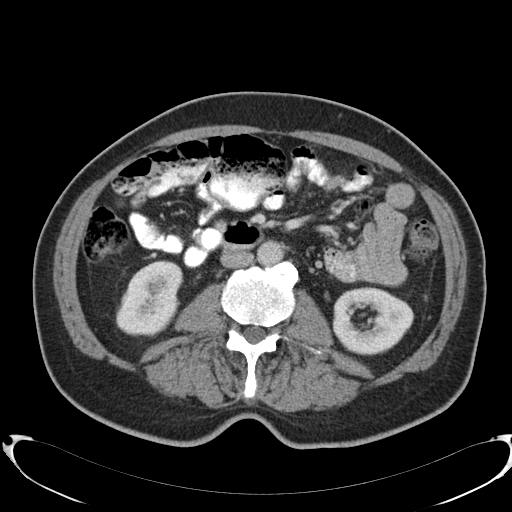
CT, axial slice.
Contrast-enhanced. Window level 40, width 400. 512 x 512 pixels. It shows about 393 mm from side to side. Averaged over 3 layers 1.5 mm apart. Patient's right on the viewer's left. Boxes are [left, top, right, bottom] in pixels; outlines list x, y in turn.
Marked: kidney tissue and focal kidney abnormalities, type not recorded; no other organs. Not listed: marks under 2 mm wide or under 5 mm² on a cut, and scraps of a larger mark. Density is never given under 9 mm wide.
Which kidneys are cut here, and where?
Right kidney tissue: outline [158, 261, 168, 261, 169, 263, 176, 264, 182, 272, 182, 281, 176, 293, 177, 306, 175, 314, 173, 315, 167, 326, 163, 330, 157, 332, 154, 335, 129, 334, 128, 332, 122, 330, 119, 324, 117, 323, 117, 314, 119, 313, 122, 300, 124, 299, 126, 292, 128, 291, 130, 281, 132, 280, 134, 275, 142, 268], at the level of its lower pole. Left kidney tissue: outline [365, 288, 380, 289, 390, 293, 398, 300, 405, 302, 410, 307, 413, 313, 412, 324, 405, 332, 403, 337, 392, 348, 384, 350, 383, 352, 373, 354, 357, 353, 353, 352, 352, 350, 349, 350, 341, 343, 334, 330, 336, 301, 345, 292, 354, 289].
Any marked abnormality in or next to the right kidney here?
No. The right kidney shows no marked abnormality here.
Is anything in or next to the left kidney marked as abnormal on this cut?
No. No focal abnormality is marked in the left kidney on this image.